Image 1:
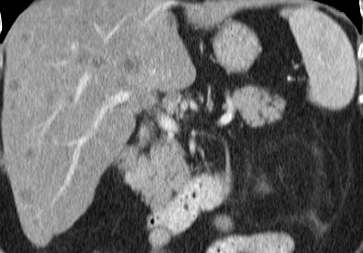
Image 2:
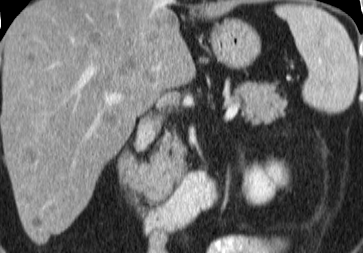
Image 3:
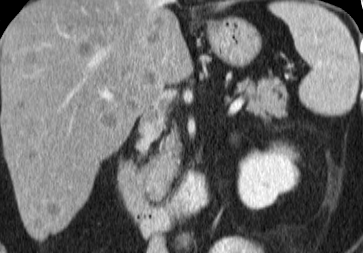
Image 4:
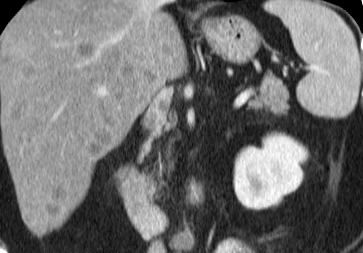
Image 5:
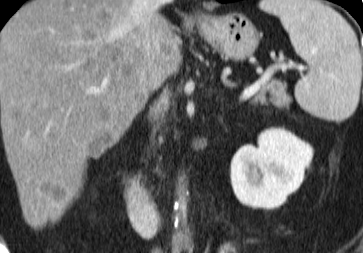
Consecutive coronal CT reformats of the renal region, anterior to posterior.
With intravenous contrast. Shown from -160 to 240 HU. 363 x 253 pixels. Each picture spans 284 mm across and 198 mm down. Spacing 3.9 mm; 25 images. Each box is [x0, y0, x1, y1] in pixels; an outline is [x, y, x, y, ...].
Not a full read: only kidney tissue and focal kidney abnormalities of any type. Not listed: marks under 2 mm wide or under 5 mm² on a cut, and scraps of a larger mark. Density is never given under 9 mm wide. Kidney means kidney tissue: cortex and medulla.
Left kidney: first seen on image 2. Image 4: left kidney [233, 132, 309, 211]. Images 1 to 5: no lesion recorded.
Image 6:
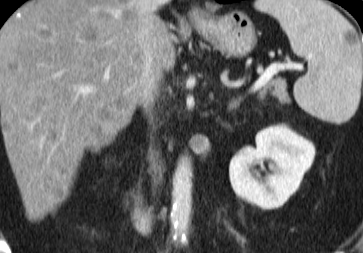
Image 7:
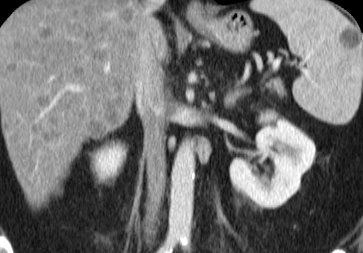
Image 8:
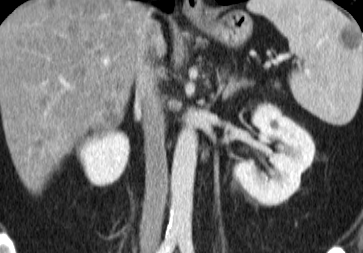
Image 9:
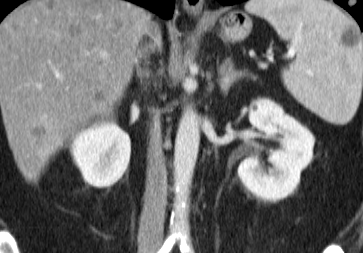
The right kidney comes into view on image 7. Image 8: right kidney [79, 130, 131, 188] and left kidney [232, 102, 317, 208]. Lesion of the left kidney, anterior mid portion, 8 by 7 mm, on images 7 to 8, widest on image 8 at [269, 118, 279, 130]. Lesion of the left kidney, anterior part, at the junction of the mid portion and upper pole, 5 by 4 mm, on image 9 at [252, 105, 258, 112].
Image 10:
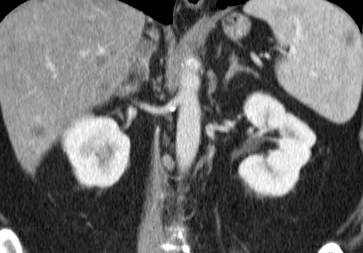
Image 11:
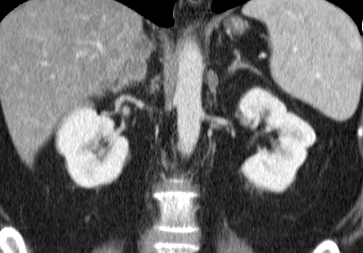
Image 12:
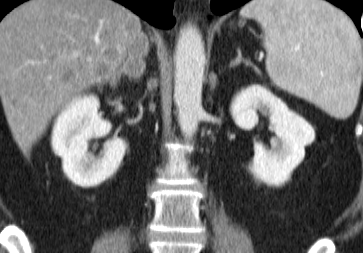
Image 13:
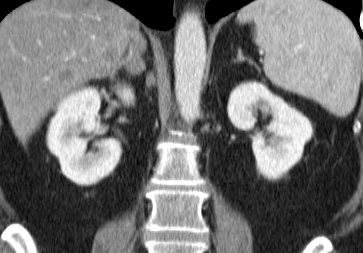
On image 10, right kidney [62, 115, 132, 190] and left kidney [238, 91, 318, 198].
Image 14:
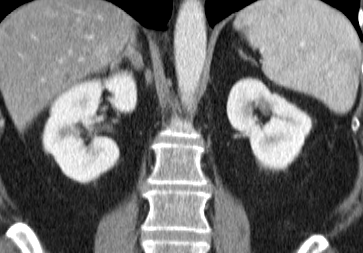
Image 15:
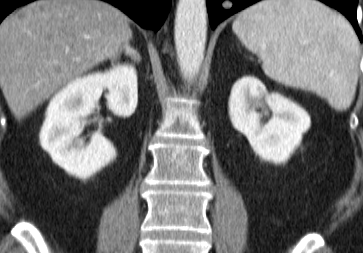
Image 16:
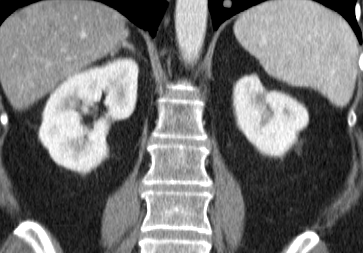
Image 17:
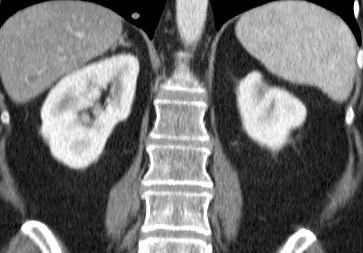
Image 17: right kidney [39, 54, 141, 171] and left kidney [235, 70, 308, 152]. No lesion is marked on images 14 to 17.
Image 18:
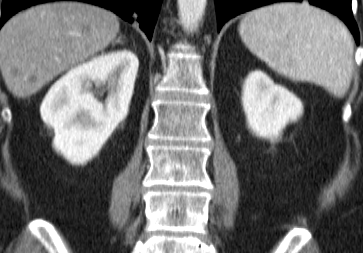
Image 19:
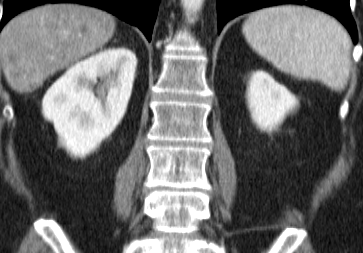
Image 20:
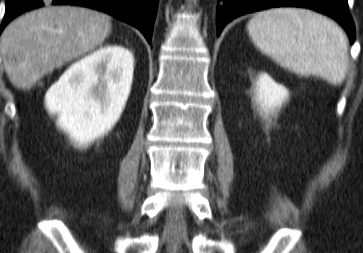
Image 19: right kidney [41, 47, 139, 159] and left kidney [246, 69, 299, 132]. No lesion is marked on images 18 to 20. Left kidney: last seen on image 20.
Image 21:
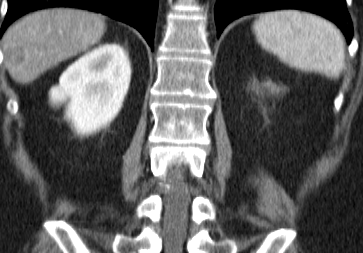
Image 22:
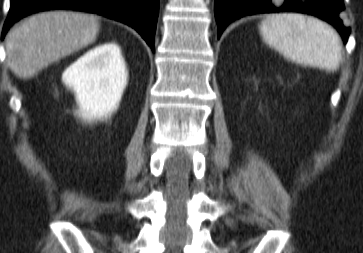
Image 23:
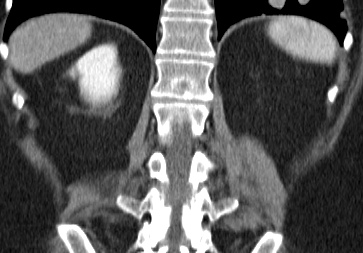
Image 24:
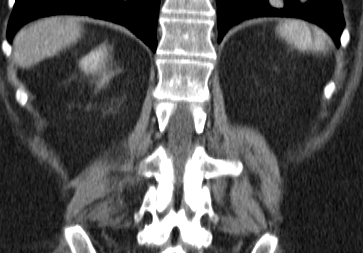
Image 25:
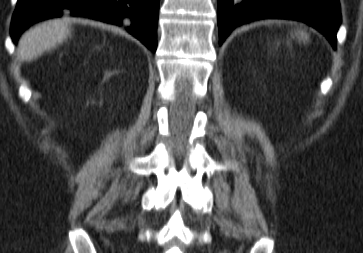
Image 22: right kidney [61, 40, 130, 125]. No lesion is marked on images 21 to 25. The right kidney ends on image 24.
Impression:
Right kidney: about 12.5 cm long, about 180 mL of kidney tissue, no marked lesions.
The left kidney measures about 12.5 cm from pole to pole (tissue volume about 160 mL), with two marked lesions.